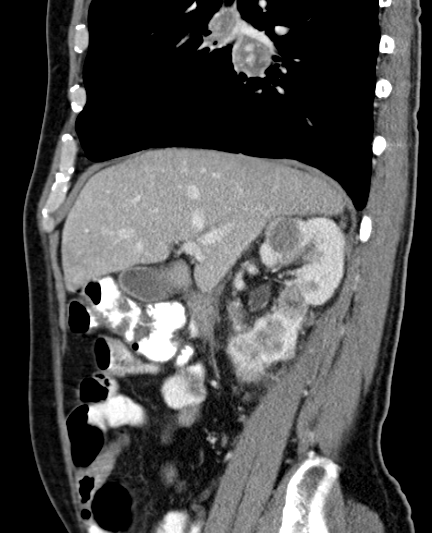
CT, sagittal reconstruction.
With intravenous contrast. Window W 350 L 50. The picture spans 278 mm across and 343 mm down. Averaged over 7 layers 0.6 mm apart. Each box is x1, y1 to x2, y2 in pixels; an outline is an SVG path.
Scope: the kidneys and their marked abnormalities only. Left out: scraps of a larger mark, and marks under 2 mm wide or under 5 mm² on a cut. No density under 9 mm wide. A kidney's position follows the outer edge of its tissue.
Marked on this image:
Right kidney tissue: in two parts, outline M273 307H277L282 313L287 316L298 317L305 313L308 316L306 322L297 332V342L294 348L286 359L271 366H265L262 371H255L247 368L238 374L230 351L231 341L241 334L247 333L255 322Z and outline M311 217H330V220L338 227L344 236L345 243L344 268L340 281L334 293L327 301L320 306L314 307H310L304 303L299 295L300 287L312 285L308 282L296 281L300 272L301 266V264L299 262L294 261L284 266L271 267L267 266L263 262L261 257V246L266 240V229L268 226L272 227L270 231V233L272 235L269 239V242L274 250L278 251L285 247L287 242L285 236L297 226L291 220H308Z.
15 x 9 mm focal lesion of the right kidney, at x1=239 y1=367 x2=264 y2=382.
Focal lesion of the right kidney, 31 x 20 mm, outline M270 321H275L281 325L279 331L281 334L280 340L283 344L282 350L275 352L271 355H264L261 358L263 362L258 360L248 361L249 357L245 348L248 346H252L254 344L256 332Z; attenuation near 85 HU, darker than the nearby kidney tissue (about 135 HU).
The right kidney has a focal lesion of 22 x 14 mm, anterior upper pole, outline M282 219L287 220L289 222L296 223L297 227L286 237L287 243L285 245V248L280 251H274L268 239L271 235L269 231L275 224Z; mean about 45 HU, lower than the kidney tissue beside it (about 105 HU).
Focal lesion of the right kidney, mid portion, 27 x 22 mm, at x1=277 y1=280 x2=313 y2=318; average density 70 HU, lower than the kidney tissue beside it (about 140 HU).